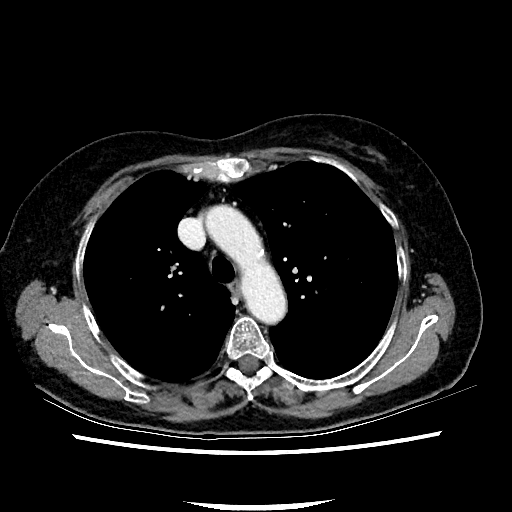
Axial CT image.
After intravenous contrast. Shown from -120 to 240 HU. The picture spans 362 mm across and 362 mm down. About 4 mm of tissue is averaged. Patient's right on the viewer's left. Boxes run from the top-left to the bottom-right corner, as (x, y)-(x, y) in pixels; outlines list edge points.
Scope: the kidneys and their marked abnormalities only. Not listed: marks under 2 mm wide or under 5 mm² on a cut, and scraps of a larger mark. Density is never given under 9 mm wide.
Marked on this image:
The slice lies above the level of the kidneys, by roughly 19 cm; no kidney tissue is cut.